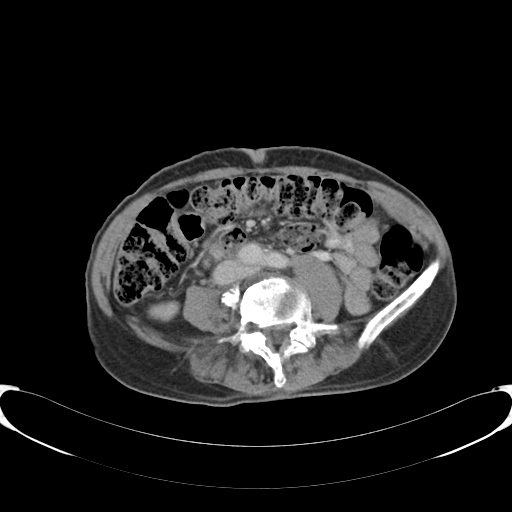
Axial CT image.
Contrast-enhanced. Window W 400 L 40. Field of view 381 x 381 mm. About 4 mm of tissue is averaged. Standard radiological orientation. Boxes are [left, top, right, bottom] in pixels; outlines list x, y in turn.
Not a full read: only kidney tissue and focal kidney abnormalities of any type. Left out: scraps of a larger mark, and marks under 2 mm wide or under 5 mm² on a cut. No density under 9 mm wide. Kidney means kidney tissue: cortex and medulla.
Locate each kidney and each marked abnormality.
Right kidney [148, 299, 180, 322]; the slice crosses its lower third. No left kidney on this image.
No focal abnormality is recorded in the right kidney on this cut.